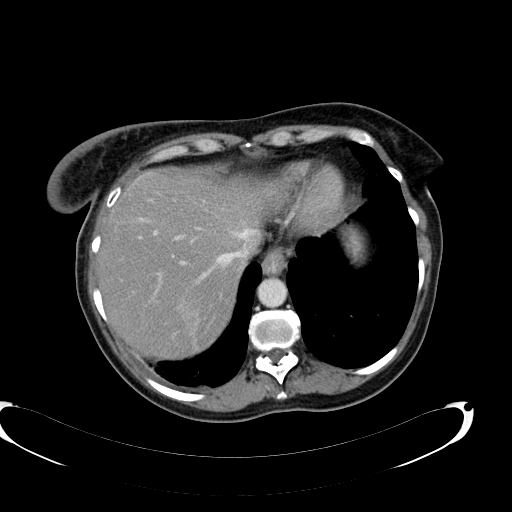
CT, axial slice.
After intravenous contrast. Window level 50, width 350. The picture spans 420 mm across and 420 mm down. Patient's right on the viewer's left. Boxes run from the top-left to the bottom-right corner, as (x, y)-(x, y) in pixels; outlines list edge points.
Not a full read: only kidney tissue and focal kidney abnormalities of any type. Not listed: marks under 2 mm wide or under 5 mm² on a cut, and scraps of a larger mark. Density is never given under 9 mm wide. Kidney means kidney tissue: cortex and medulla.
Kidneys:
The slice lies above the level of the kidneys, by roughly 4 cm; no kidney tissue is cut.